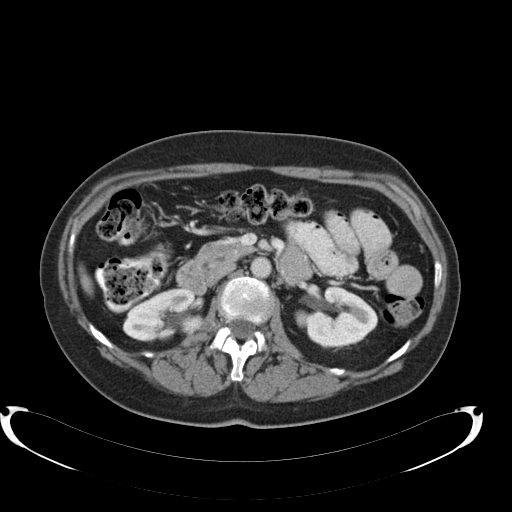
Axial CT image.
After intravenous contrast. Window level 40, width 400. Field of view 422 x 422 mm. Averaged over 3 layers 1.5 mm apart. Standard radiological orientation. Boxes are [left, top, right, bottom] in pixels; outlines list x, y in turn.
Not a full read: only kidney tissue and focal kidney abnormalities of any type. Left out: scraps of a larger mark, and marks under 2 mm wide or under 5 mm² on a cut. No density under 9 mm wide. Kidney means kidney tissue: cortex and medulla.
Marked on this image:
Right kidney tissue: in two parts, outline [177, 289, 192, 292, 194, 294, 194, 301, 192, 305, 182, 312, 171, 312, 169, 309, 167, 309, 161, 316, 160, 318, 163, 320, 163, 328, 161, 329, 164, 330, 170, 329, 172, 331, 170, 336, 166, 337, 165, 339, 158, 339, 154, 341, 140, 341, 133, 339, 132, 337, 126, 334, 123, 330, 123, 324, 126, 321, 127, 315, 133, 308, 149, 300, 150, 298, 160, 294, 161, 292] and outline [198, 315, 201, 318, 201, 323, 199, 328, 193, 332, 192, 334, 188, 334, 187, 332, 184, 332, 182, 329, 182, 323, 185, 323, 188, 320, 192, 319]. The left renal parenchyma is at [294, 284, 380, 349], at the level of its middle third.
No focal abnormality is recorded in either kidney on this cut.